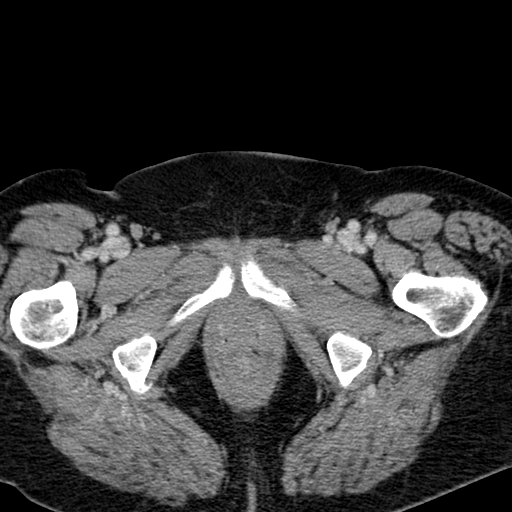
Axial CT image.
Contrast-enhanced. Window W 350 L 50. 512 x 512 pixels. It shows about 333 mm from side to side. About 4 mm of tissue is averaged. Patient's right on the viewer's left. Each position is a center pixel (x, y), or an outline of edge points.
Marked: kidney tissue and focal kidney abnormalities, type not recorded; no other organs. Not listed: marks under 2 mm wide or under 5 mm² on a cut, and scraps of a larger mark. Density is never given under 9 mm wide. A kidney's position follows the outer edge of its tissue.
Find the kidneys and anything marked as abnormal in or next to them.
This slice is roughly 20 cm below the level of the kidneys and shows no kidney.